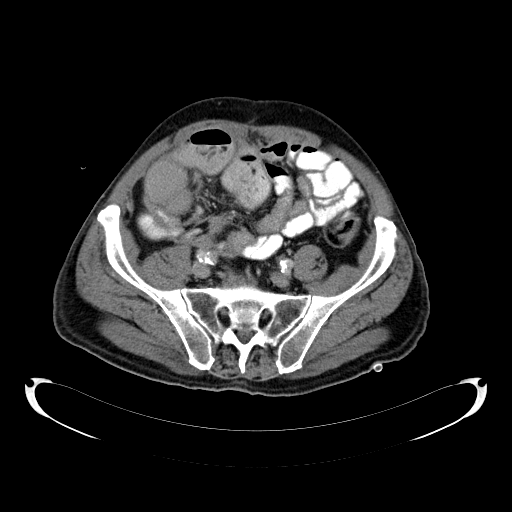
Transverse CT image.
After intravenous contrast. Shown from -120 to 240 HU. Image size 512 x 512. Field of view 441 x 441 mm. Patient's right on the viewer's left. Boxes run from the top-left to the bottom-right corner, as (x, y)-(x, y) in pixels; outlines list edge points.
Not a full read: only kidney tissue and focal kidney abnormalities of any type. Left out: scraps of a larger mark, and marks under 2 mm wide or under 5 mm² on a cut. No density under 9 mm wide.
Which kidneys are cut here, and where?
This slice is roughly 4 cm below the level of the kidneys and shows no kidney.
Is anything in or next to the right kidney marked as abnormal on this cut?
No.
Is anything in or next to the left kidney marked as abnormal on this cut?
No.